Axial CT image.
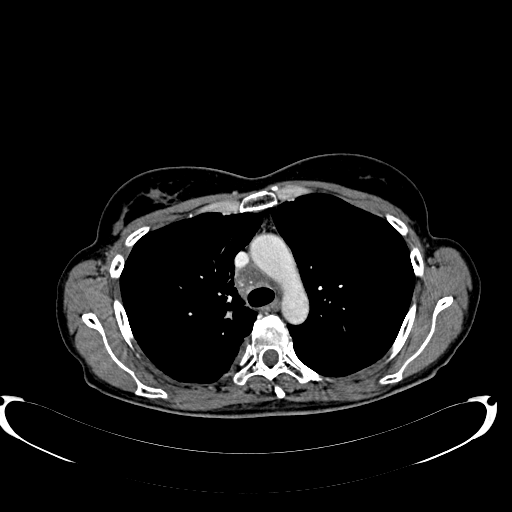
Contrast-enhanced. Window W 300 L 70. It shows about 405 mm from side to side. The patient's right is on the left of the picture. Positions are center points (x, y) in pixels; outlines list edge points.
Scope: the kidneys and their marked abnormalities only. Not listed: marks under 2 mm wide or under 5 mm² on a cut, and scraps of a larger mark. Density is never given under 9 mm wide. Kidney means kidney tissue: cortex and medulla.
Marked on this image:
This slice is about 19 cm above the level of the kidney and shows no kidney.